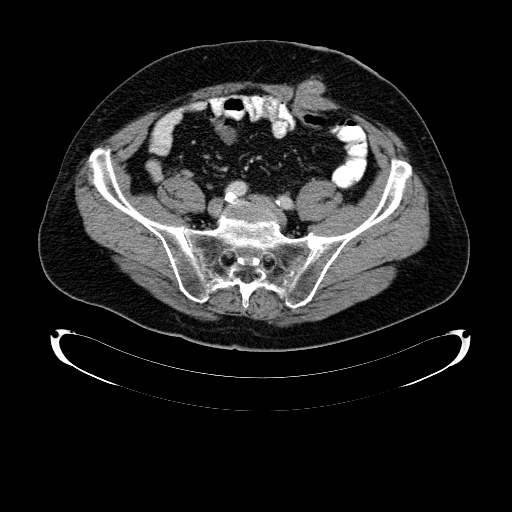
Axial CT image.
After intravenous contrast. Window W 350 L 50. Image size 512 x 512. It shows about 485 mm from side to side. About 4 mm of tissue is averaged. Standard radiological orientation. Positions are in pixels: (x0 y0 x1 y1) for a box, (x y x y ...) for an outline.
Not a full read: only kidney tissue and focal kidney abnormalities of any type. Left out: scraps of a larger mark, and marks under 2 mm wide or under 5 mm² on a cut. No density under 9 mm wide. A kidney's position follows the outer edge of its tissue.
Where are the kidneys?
The slice lies below the level of the kidneys, by about 7 cm; no kidney tissue is cut.
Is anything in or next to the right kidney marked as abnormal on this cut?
No.
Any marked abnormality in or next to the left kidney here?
No.